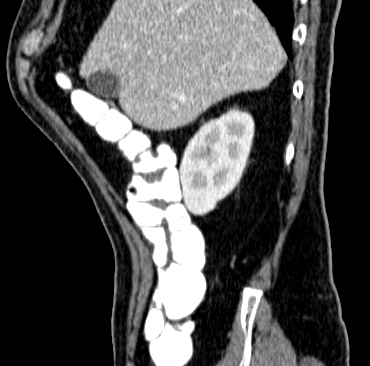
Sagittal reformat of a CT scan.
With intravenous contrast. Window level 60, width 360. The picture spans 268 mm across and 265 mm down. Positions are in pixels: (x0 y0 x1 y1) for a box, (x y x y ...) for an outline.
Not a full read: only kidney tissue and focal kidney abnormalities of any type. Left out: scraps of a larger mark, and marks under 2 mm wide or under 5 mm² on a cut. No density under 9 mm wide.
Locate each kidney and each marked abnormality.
The right renal parenchyma is at (178 108 255 215).
No focal abnormality is marked in the right kidney on this image.